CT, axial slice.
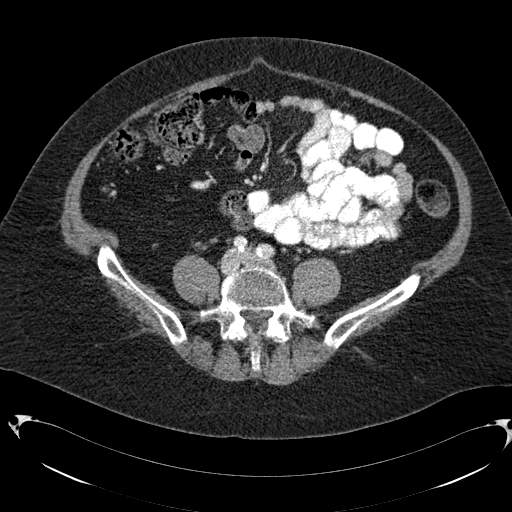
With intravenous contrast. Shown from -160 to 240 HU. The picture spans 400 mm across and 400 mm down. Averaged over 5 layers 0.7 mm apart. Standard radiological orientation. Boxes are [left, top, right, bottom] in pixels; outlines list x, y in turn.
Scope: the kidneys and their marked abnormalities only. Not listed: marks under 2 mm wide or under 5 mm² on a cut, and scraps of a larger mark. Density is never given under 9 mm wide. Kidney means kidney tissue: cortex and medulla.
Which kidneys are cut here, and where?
This slice is less than 3 cm below the level of the kidneys and shows no kidney.
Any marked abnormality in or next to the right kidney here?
No.
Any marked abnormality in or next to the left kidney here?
No.